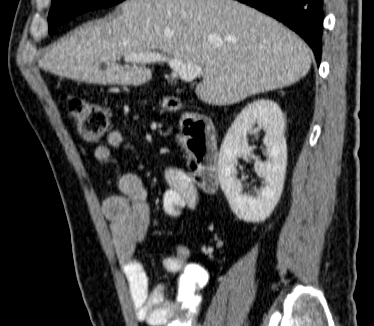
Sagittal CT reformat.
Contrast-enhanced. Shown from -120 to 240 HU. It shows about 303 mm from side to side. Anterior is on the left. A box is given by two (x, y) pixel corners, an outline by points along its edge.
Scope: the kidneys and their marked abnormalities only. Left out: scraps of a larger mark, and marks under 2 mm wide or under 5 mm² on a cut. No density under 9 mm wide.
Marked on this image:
Right kidney (216, 100)-(289, 224).